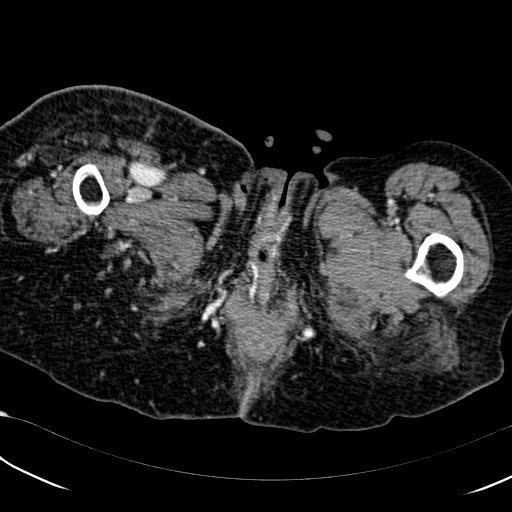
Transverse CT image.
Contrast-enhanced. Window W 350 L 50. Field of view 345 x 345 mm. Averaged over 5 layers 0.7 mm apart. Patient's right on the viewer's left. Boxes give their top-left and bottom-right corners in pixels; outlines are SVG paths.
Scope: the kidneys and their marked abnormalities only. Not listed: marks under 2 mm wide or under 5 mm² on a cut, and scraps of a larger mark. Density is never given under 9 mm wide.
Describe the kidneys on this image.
This slice is about 25 cm below the level of the kidney and shows no kidney.